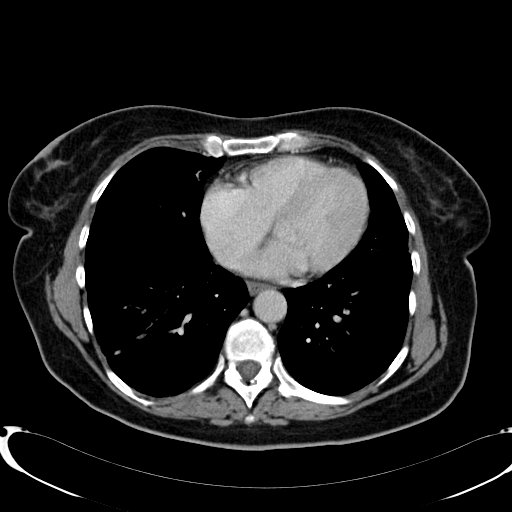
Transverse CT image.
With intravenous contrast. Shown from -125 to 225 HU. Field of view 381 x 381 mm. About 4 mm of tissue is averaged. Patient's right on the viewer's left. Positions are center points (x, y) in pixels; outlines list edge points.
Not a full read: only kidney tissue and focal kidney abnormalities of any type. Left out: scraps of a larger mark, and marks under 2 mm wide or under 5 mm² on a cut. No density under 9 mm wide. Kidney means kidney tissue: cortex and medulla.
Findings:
No kidney is on this slice, which lies about 8 cm above the level of the kidneys.